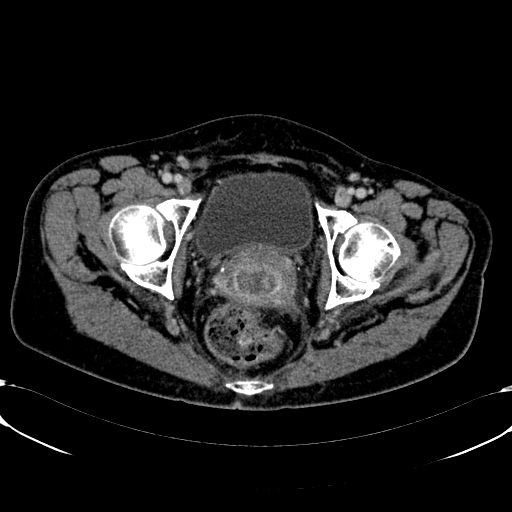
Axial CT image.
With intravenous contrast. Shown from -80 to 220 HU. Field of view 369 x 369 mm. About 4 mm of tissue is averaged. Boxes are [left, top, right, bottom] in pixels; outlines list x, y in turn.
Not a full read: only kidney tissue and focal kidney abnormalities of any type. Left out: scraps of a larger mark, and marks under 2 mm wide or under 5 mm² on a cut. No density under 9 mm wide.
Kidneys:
This slice is roughly 15 cm below the level of the kidneys and shows no kidney.